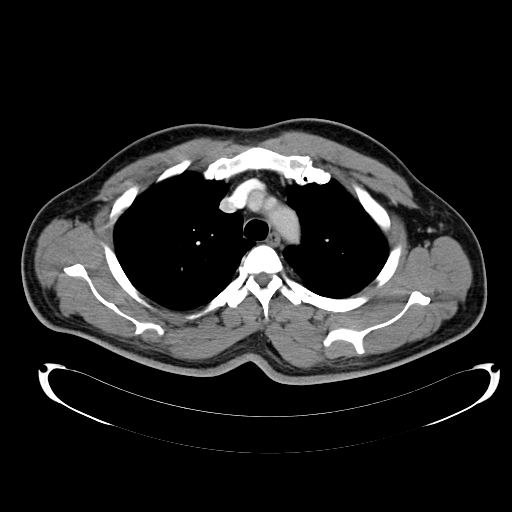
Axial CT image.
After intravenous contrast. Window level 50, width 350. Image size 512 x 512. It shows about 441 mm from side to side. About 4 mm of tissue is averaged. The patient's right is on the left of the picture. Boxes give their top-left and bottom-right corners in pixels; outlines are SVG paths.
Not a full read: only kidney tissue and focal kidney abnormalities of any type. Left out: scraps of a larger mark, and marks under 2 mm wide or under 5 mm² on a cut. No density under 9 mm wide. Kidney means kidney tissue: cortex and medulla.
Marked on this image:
No kidney is on this slice, which lies roughly 19 cm above the level of the kidneys.